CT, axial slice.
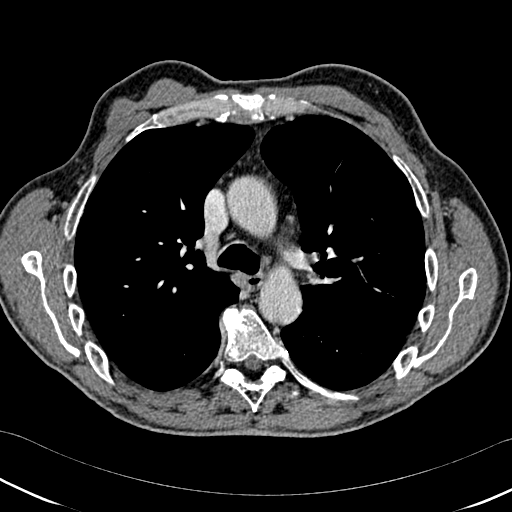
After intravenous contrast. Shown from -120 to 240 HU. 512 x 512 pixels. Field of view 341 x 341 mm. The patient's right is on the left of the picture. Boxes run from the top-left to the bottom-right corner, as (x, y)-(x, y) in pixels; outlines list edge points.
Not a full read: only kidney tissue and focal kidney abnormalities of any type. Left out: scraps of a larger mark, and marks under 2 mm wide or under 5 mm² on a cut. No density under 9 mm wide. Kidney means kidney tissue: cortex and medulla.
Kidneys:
No kidney is on this slice, which lies roughly 16 cm above the level of the kidneys.